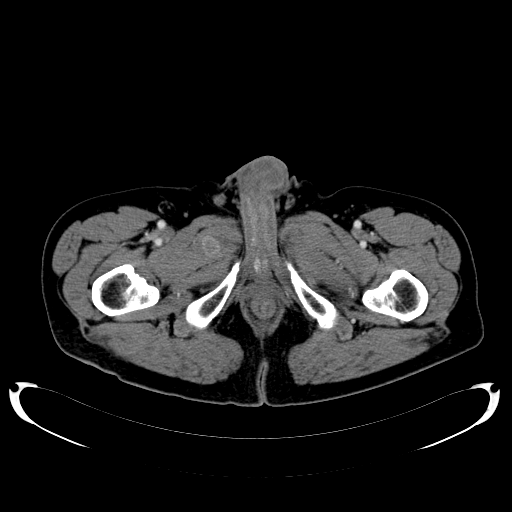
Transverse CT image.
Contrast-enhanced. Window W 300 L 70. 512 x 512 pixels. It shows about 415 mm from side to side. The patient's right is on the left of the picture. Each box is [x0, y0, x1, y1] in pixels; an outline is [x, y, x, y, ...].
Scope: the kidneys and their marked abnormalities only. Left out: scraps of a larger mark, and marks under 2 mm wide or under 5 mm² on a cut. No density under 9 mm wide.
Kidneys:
This slice is roughly 24 cm below the level of the kidneys and shows no kidney.